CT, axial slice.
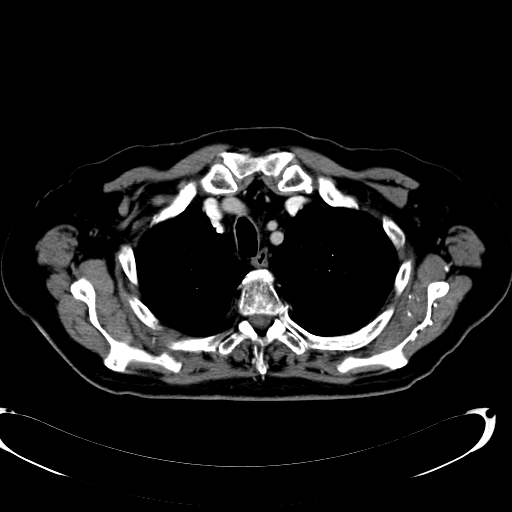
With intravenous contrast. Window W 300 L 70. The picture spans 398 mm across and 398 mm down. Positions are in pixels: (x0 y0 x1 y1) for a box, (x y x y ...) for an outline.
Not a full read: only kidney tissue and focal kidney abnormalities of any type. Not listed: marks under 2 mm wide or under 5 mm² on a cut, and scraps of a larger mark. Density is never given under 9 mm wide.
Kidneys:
The slice lies above the level of the kidneys, by roughly 22 cm; no kidney tissue is cut.